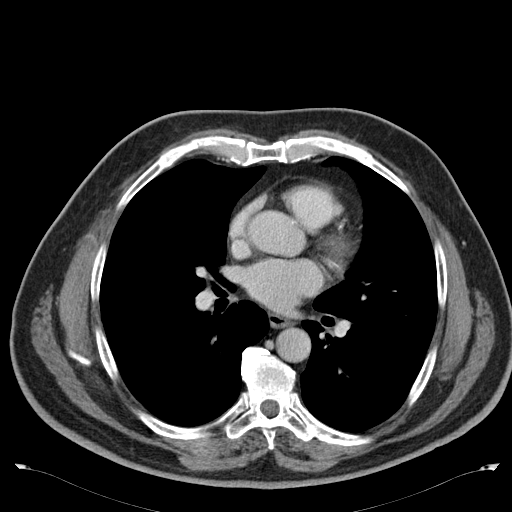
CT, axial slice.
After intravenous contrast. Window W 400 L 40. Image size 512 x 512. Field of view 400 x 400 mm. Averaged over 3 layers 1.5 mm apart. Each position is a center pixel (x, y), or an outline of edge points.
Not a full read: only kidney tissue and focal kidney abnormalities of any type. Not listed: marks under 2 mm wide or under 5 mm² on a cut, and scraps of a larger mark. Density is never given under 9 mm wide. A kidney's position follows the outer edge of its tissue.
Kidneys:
No kidney is on this slice, which lies roughly 12 cm above the level of the kidneys.